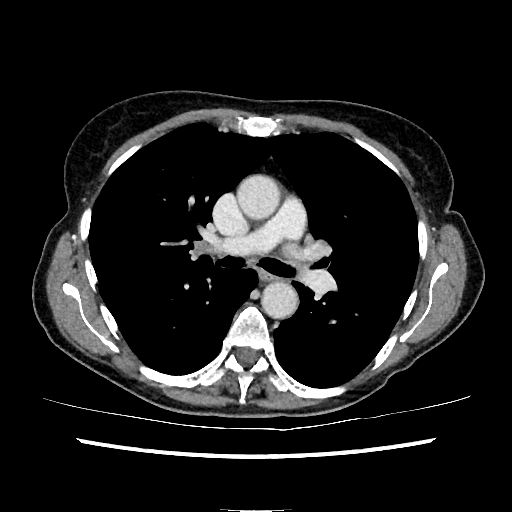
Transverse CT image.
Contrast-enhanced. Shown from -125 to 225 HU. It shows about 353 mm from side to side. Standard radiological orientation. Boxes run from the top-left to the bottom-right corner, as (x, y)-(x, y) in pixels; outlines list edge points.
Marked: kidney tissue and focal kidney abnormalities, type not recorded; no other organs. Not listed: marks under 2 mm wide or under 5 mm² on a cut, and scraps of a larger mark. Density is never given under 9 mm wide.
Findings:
This slice is roughly 15 cm above the level of the kidneys and shows no kidney.